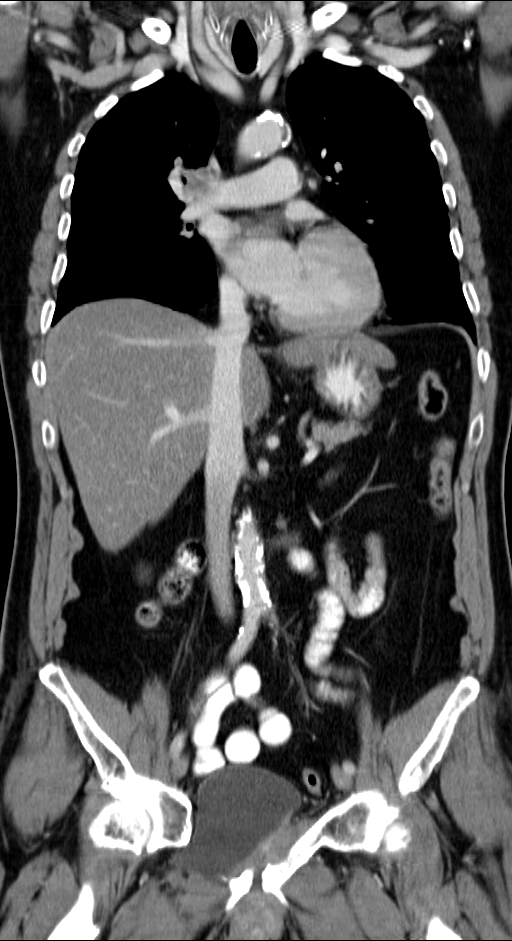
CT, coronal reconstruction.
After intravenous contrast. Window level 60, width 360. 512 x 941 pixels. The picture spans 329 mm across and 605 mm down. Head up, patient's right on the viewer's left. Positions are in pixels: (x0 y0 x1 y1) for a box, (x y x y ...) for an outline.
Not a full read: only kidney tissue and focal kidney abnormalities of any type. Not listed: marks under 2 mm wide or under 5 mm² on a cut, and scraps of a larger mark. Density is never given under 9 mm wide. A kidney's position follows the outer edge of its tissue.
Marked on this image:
On the right, this cut meets only the focal abnormality; it joins the kidney tissue on other slices. No left kidney on this image.
Right renal focal abnormality, at (136 569 148 576); only its edge is cut here.